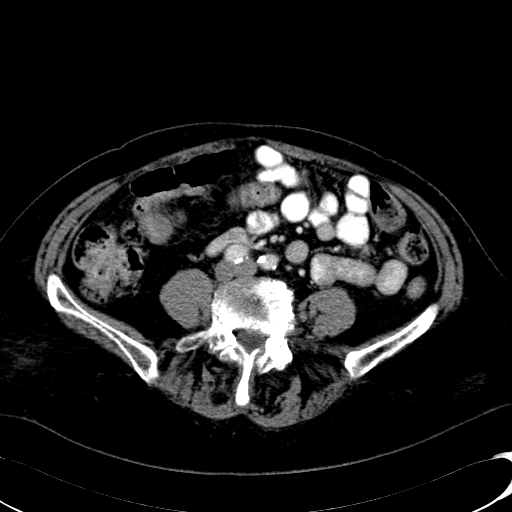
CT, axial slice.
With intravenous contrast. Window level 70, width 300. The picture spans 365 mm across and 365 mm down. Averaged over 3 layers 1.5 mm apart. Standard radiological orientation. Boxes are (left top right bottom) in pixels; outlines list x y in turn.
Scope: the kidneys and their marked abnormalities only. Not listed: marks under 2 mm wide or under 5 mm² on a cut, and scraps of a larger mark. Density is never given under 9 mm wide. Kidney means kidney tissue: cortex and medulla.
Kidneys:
The slice lies below the level of the kidneys, by less than 3 cm; no kidney tissue is cut.